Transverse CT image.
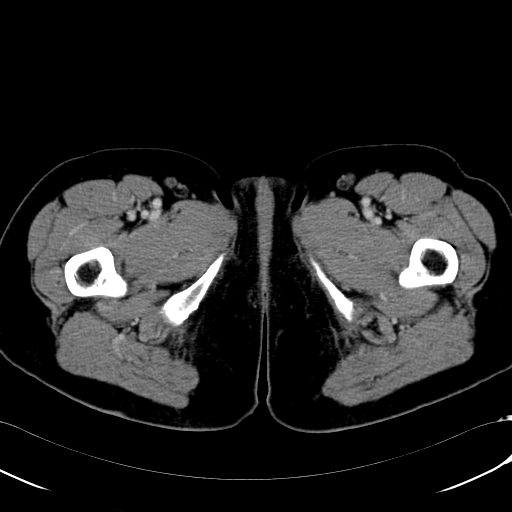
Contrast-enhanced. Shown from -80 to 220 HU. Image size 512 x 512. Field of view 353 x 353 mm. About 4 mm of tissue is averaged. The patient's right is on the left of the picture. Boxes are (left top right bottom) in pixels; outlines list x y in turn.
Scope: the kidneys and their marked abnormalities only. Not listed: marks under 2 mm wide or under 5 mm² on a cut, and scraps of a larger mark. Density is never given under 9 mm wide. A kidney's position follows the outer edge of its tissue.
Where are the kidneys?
This slice is roughly 23 cm below the level of the kidneys and shows no kidney.
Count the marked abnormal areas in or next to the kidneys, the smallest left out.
None.